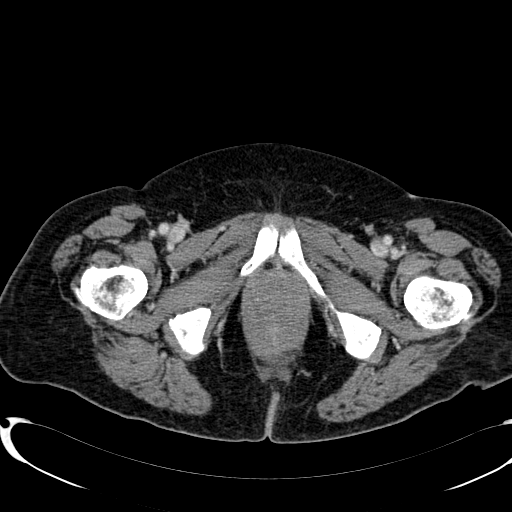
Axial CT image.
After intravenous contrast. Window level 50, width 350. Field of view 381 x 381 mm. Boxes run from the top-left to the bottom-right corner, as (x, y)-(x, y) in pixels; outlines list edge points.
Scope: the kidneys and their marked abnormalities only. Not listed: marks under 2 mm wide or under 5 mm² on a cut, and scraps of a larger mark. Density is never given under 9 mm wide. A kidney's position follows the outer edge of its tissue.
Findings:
This slice is about 19 cm below the level of the kidneys and shows no kidney.